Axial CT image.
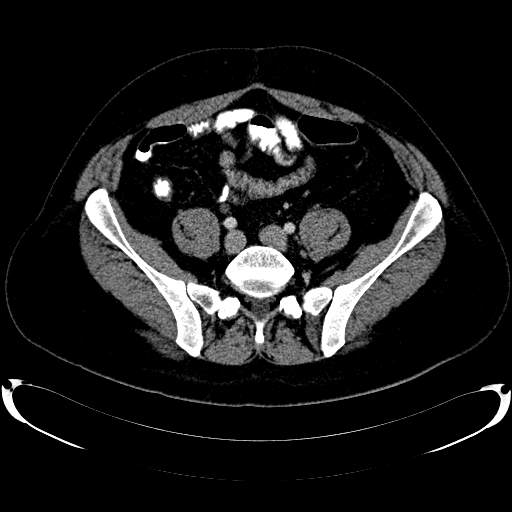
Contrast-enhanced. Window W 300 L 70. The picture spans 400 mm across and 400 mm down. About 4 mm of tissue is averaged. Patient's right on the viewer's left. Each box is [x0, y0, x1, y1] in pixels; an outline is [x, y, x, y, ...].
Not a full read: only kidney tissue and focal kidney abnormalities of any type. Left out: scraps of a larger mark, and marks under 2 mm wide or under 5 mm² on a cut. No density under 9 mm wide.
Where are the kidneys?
The slice lies below the level of the kidneys, by about 8 cm; no kidney tissue is cut.
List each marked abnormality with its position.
None.